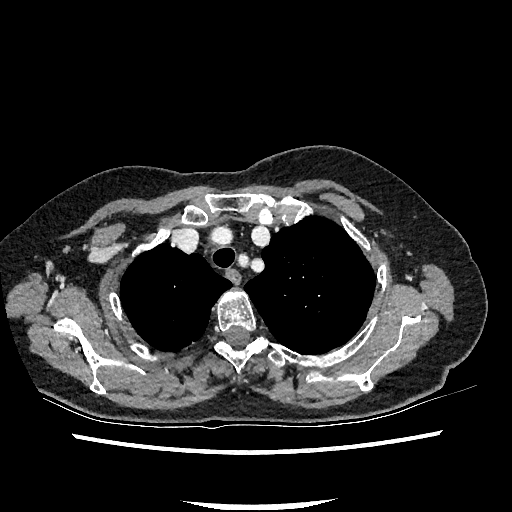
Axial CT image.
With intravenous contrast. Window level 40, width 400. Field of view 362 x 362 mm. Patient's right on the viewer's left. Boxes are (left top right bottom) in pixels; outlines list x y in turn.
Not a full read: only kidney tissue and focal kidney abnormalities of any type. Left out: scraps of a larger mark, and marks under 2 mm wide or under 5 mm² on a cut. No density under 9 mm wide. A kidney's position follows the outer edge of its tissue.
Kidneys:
This slice is roughly 23 cm above the level of the kidneys and shows no kidney.